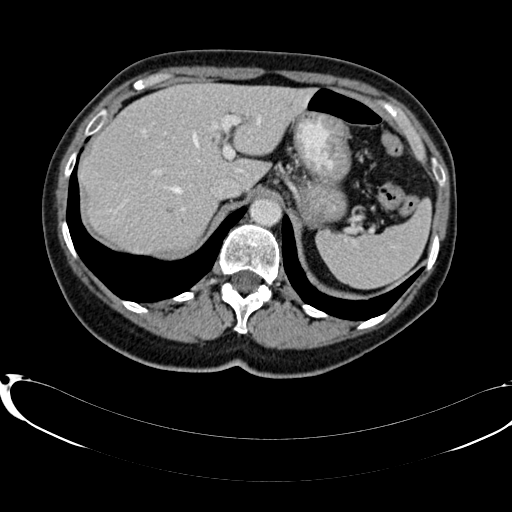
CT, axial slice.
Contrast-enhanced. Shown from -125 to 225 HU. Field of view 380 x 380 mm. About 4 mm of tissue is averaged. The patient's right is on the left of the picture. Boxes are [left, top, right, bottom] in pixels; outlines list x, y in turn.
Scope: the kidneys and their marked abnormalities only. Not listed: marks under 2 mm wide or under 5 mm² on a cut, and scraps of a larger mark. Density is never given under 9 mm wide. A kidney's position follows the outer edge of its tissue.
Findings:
The slice lies above the level of the kidneys, by less than 3 cm; no kidney tissue is cut.